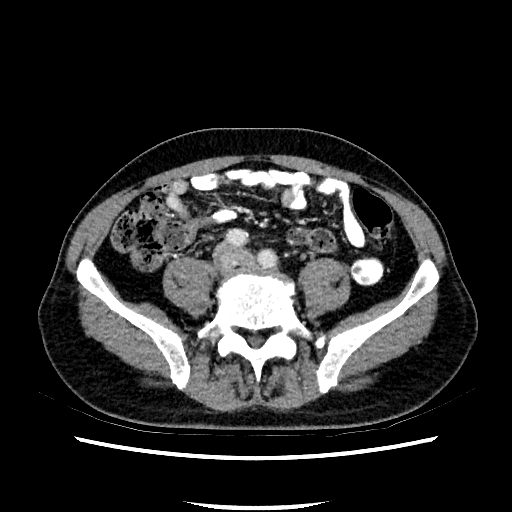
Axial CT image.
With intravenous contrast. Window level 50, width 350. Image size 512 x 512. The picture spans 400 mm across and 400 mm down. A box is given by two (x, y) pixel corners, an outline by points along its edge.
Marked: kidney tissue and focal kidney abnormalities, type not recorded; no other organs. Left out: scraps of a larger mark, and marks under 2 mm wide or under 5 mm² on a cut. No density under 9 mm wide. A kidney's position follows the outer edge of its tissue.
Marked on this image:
No kidney is on this slice, which lies about 7 cm below the level of the kidneys.